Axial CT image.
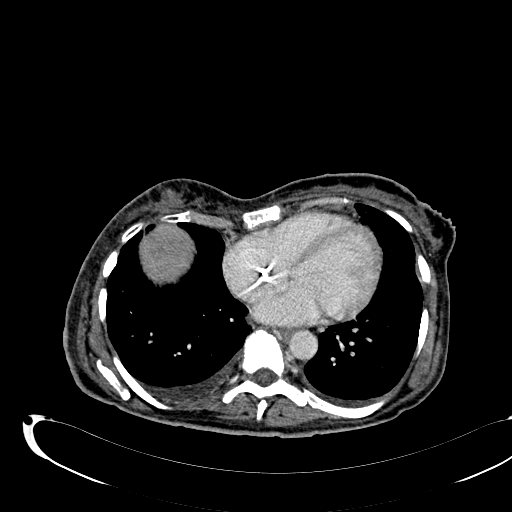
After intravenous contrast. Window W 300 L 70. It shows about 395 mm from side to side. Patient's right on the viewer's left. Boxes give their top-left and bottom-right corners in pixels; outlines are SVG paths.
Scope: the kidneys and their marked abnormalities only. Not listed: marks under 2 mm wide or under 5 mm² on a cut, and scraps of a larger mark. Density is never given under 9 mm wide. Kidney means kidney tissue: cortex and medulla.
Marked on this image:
The slice lies above the level of the kidneys, by roughly 7 cm; no kidney tissue is cut.